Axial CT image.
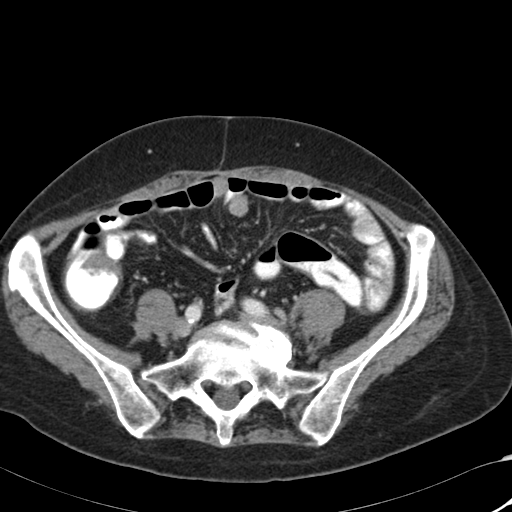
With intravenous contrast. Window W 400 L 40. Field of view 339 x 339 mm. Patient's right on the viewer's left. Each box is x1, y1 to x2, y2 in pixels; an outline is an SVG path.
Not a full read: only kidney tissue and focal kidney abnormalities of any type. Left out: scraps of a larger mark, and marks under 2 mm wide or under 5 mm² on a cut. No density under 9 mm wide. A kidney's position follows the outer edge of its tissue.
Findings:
No kidney is on this slice, which lies roughly 6 cm below the level of the kidney.